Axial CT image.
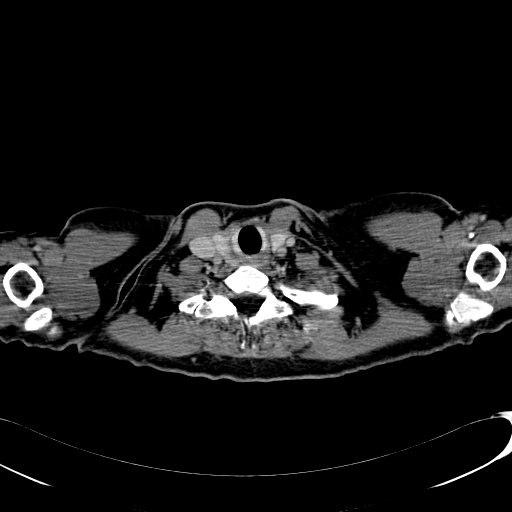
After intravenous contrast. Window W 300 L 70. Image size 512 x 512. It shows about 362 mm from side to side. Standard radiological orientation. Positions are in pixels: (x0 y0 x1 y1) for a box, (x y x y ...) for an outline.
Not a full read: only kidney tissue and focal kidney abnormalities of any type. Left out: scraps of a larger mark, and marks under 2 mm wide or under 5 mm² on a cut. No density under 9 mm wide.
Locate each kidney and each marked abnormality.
The slice lies above the level of the kidneys, by roughly 22 cm; no kidney tissue is cut.